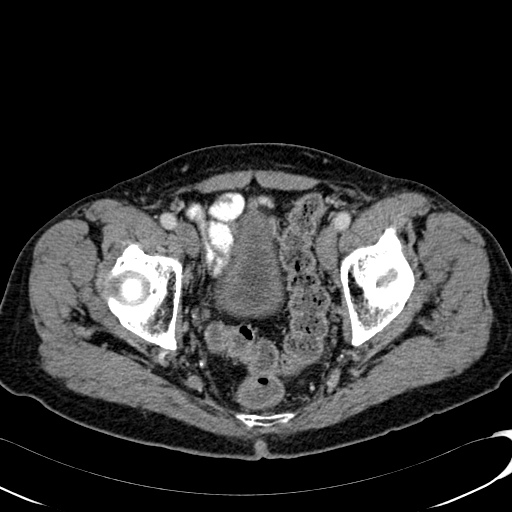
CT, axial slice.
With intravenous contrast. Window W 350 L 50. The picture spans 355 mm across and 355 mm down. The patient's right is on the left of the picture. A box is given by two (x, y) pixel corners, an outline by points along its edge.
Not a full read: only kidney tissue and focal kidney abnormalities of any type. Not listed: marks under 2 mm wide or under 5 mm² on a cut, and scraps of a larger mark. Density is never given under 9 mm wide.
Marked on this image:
This slice is about 14 cm below the level of the kidneys and shows no kidney.